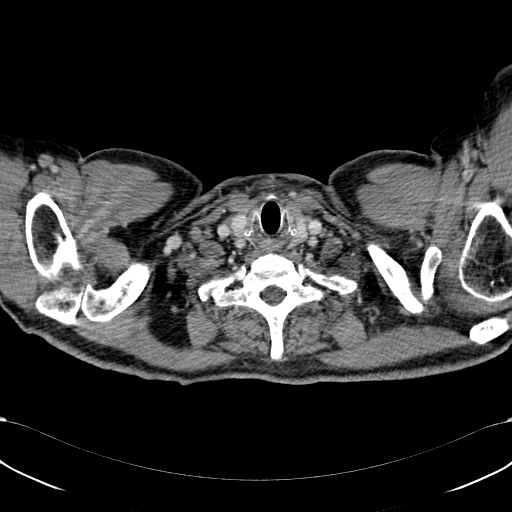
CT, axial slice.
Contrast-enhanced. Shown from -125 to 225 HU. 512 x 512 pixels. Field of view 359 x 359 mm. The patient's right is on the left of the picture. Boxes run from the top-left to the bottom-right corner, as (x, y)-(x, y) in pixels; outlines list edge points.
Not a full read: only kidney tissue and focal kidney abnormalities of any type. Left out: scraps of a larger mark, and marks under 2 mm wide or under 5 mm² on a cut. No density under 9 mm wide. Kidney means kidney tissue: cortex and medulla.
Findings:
The slice lies above the level of the kidneys, by roughly 29 cm; no kidney tissue is cut.